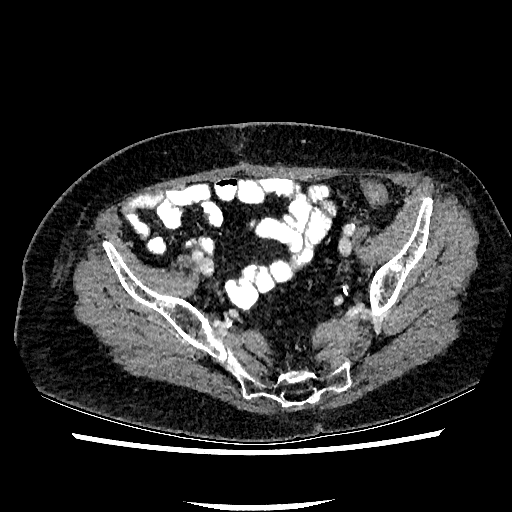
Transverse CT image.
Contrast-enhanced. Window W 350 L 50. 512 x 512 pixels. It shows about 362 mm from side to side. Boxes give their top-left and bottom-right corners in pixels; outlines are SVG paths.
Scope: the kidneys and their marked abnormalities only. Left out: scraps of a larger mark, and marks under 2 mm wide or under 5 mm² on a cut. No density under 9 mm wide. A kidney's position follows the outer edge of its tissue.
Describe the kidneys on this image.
This slice is roughly 9 cm below the level of the kidneys and shows no kidney.